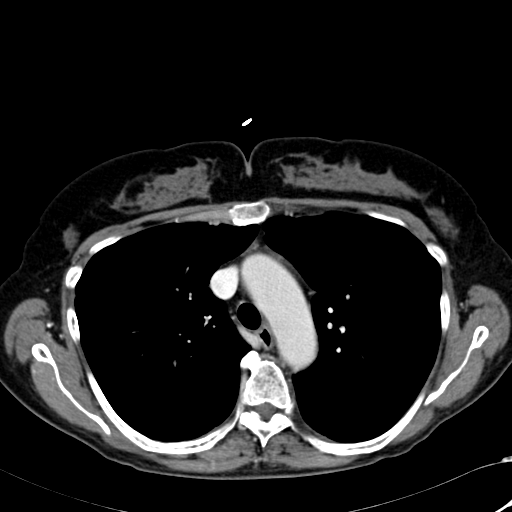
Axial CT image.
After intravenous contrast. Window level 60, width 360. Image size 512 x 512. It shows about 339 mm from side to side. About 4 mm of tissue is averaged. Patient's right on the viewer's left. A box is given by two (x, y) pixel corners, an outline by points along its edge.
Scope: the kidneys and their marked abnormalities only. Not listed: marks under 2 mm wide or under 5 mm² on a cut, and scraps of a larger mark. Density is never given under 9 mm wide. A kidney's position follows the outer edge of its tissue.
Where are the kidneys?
The slice lies above the level of the kidney, by roughly 18 cm; no kidney tissue is cut.
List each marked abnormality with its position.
None.